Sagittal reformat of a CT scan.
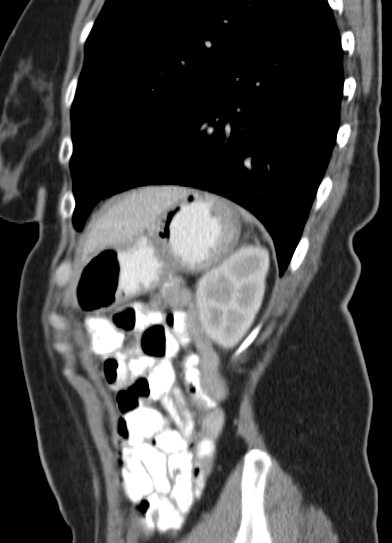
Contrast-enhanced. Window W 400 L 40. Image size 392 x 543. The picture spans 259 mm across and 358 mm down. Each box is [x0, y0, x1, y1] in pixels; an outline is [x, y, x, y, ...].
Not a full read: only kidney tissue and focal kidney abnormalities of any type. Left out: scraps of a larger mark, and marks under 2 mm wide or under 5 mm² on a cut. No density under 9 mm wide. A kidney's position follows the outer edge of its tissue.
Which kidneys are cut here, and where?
Left kidney tissue: outline [248, 245, 263, 247, 268, 252, 269, 267, 265, 283, 264, 297, 260, 309, 245, 336, 232, 348, 223, 350, 210, 340, 200, 327, 198, 316, 197, 281, 208, 271, 224, 262, 237, 250].
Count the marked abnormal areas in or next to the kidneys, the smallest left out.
None.
No focal lesion is recorded in the left kidney on this cut.